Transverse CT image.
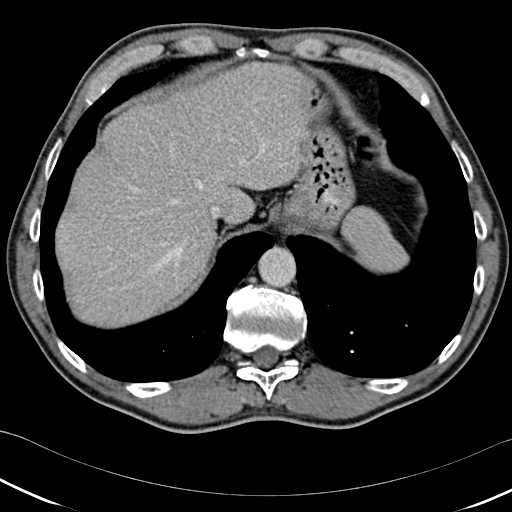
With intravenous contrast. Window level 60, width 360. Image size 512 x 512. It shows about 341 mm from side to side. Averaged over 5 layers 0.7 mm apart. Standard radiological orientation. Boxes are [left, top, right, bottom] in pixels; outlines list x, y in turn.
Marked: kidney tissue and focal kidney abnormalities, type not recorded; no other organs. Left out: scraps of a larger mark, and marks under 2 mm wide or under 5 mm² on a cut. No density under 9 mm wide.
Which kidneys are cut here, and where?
The slice lies above the level of the kidneys, by less than 3 cm; no kidney tissue is cut.
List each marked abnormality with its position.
None.